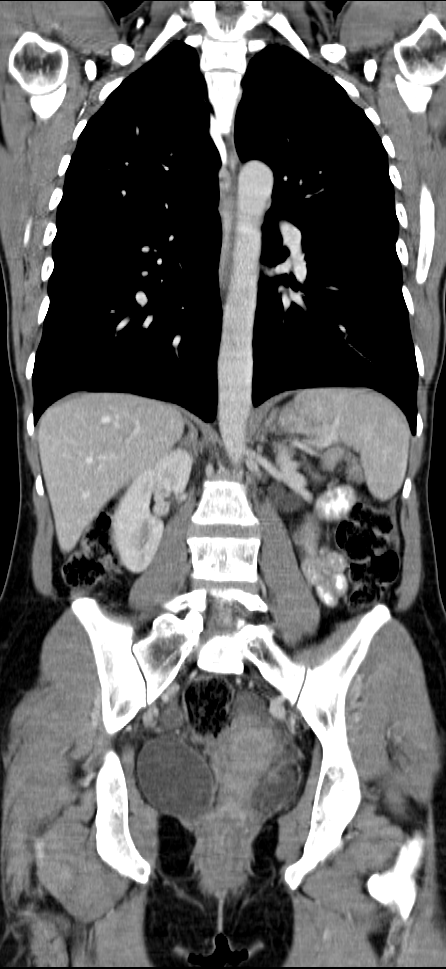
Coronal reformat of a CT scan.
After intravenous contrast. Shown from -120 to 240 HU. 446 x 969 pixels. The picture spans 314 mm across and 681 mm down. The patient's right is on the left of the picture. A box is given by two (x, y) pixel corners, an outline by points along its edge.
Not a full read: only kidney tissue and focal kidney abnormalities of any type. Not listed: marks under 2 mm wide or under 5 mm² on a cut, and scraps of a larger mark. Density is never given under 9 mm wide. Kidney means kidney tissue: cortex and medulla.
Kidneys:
Right kidney tissue: outline (178, 449) (183, 450) (191, 460) (191, 469) (188, 481) (183, 491) (155, 491) (152, 494) (151, 501) (149, 503) (149, 509) (153, 516) (162, 520) (162, 537) (160, 539) (160, 544) (151, 563) (140, 574) (134, 574) (127, 569) (122, 563) (116, 548) (116, 510) (121, 498) (136, 477) (152, 466) (160, 458). Left kidney (275, 444)-(293, 460).
[{"finding": "lesion", "kidney": "left", "site": "lower third", "size": "6 by 6 mm", "notes": "on this cut it lies apart from the kidney tissue, which it reaches on other slices", "location": "(293, 534)-(303, 545)"}]